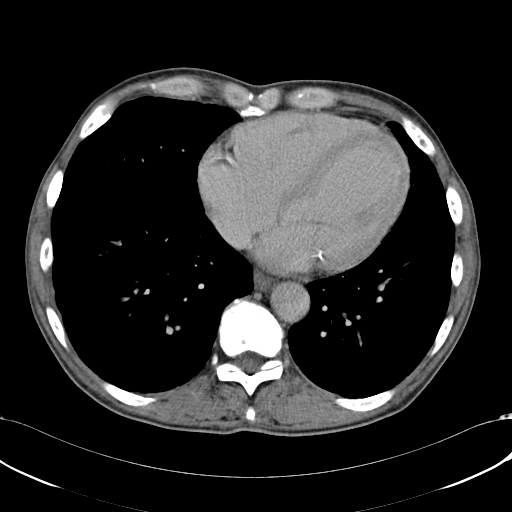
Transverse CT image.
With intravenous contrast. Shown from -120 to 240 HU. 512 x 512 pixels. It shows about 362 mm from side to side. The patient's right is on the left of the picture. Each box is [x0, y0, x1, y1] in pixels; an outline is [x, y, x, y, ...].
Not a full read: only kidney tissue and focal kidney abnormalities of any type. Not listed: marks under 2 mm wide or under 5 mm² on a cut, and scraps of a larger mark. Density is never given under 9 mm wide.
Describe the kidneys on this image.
No kidney is on this slice, which lies roughly 7 cm above the level of the kidneys.